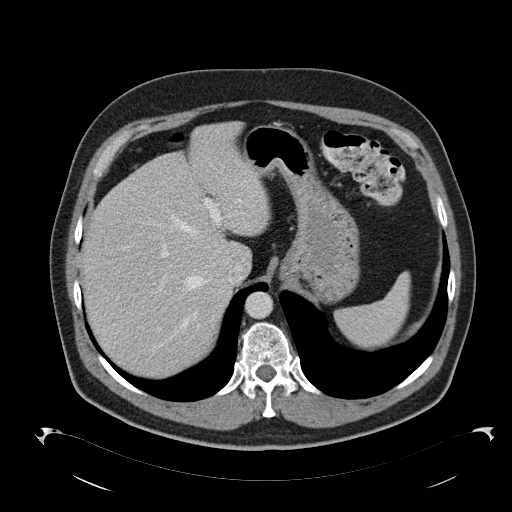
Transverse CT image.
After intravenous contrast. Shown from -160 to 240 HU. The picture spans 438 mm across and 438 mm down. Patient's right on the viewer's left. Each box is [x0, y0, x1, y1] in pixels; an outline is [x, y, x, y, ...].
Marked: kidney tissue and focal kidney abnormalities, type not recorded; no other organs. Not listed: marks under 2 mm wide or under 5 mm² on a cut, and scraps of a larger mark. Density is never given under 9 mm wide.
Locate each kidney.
The slice lies above the level of the kidneys, by about 3 cm; no kidney tissue is cut.
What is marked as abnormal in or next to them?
None.